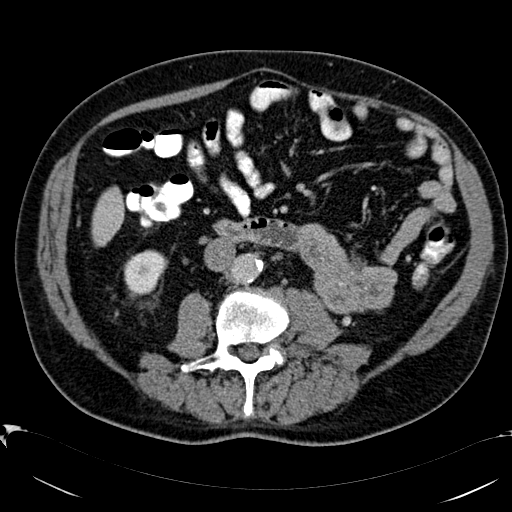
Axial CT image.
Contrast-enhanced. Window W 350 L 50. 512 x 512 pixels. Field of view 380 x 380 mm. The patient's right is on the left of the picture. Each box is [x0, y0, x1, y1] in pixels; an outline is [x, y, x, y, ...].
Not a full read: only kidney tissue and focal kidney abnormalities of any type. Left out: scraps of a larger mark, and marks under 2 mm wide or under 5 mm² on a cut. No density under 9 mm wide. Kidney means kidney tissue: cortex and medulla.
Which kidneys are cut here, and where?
The right renal parenchyma is at [123, 249, 169, 298], at the level of its lower third. No left kidney on this image.
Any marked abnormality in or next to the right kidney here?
No. No focal abnormality is marked in the right kidney on this image.
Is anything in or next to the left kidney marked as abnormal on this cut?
No.